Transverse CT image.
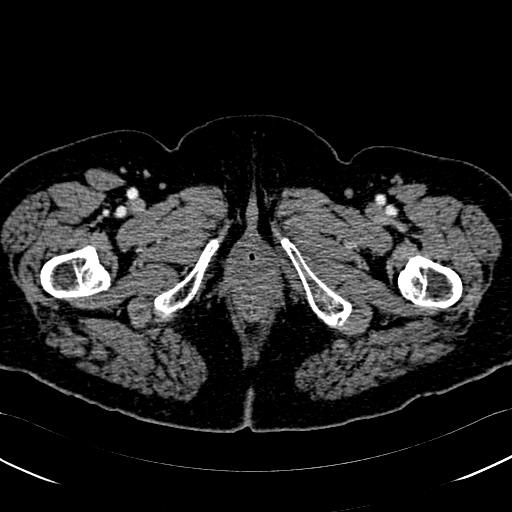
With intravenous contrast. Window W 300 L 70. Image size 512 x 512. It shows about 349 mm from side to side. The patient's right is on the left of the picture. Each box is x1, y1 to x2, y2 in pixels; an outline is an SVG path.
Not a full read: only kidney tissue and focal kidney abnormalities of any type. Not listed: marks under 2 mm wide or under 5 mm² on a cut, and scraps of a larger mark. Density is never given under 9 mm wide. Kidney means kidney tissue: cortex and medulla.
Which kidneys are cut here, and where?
This slice is roughly 21 cm below the level of the kidneys and shows no kidney.
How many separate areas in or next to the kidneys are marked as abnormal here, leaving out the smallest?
None.